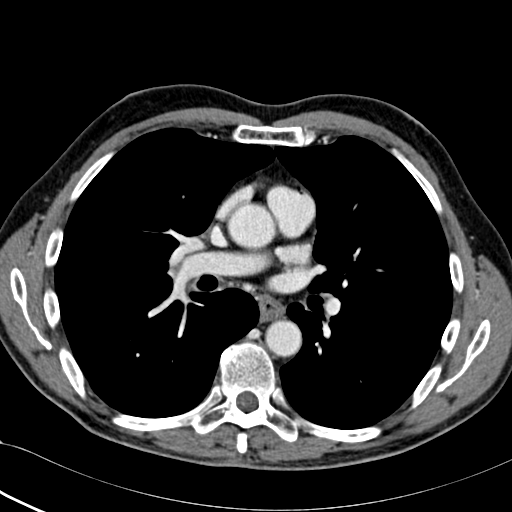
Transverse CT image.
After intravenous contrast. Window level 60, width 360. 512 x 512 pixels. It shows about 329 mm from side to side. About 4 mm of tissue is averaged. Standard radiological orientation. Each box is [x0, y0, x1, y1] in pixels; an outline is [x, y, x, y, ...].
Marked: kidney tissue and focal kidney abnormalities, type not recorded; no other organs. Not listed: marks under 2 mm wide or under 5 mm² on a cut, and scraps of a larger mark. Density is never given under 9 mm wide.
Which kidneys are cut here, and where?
No kidney is on this slice, which lies about 14 cm above the level of the kidney.
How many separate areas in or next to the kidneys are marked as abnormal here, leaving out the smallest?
None.